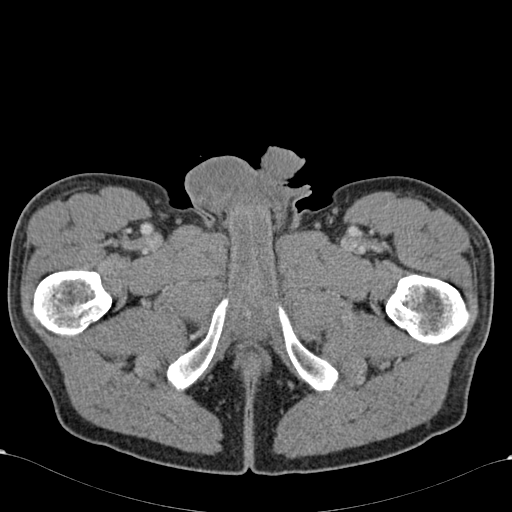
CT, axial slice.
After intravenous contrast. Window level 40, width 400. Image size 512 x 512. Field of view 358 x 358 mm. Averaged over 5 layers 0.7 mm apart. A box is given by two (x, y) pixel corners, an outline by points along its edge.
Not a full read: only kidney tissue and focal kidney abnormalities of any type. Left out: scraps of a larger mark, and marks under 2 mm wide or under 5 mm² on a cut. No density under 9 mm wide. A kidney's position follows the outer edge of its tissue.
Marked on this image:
This slice is about 23 cm below the level of the kidney and shows no kidney.